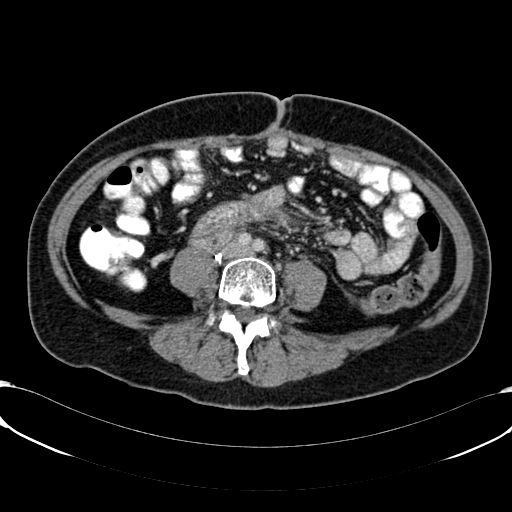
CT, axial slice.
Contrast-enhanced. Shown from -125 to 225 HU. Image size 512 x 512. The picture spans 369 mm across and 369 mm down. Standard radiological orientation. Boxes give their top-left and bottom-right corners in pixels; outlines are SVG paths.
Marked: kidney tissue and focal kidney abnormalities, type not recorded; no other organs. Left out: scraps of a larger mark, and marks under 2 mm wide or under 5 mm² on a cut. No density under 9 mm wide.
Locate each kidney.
The slice lies below the level of the kidneys, by less than 3 cm; no kidney tissue is cut.
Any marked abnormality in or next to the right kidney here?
No.
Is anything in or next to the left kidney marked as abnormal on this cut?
No.